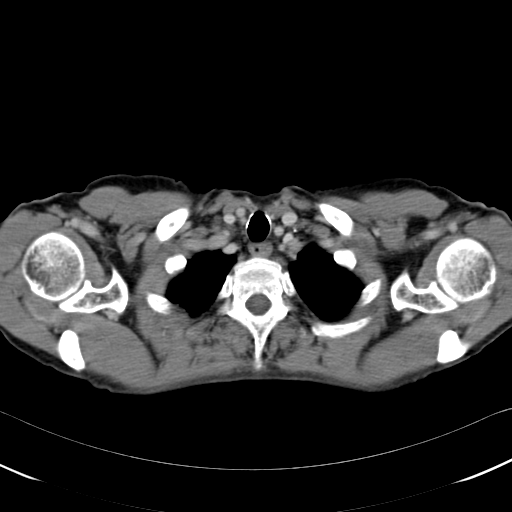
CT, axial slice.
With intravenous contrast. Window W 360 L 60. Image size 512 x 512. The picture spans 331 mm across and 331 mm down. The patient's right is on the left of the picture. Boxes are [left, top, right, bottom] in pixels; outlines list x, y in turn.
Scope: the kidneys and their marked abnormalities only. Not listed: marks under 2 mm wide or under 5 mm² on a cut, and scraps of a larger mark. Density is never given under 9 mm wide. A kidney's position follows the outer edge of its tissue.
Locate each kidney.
The slice lies above the level of the kidneys, by roughly 24 cm; no kidney tissue is cut.
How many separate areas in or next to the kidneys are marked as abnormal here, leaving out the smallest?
None.